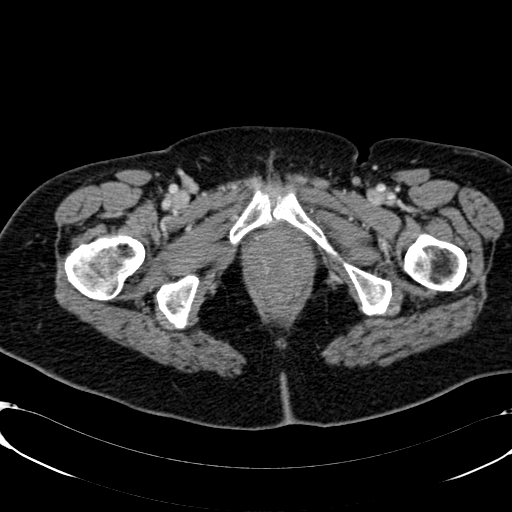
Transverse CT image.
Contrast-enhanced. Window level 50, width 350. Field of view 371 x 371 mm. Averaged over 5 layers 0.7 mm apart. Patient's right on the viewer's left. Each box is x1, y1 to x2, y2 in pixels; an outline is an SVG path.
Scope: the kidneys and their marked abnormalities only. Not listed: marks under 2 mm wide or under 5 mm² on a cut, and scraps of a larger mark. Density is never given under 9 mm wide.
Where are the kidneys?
The slice lies below the level of the kidneys, by roughly 21 cm; no kidney tissue is cut.
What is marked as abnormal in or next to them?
None.